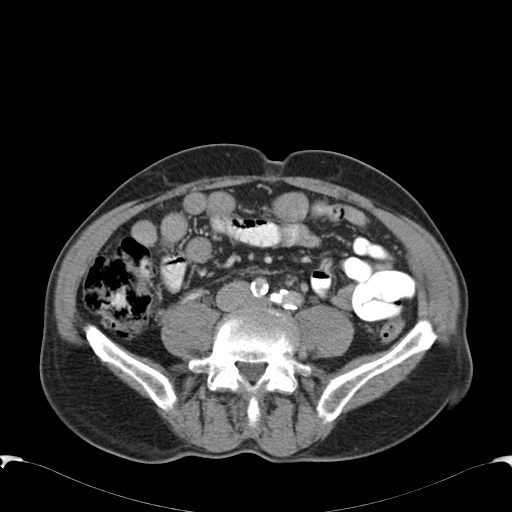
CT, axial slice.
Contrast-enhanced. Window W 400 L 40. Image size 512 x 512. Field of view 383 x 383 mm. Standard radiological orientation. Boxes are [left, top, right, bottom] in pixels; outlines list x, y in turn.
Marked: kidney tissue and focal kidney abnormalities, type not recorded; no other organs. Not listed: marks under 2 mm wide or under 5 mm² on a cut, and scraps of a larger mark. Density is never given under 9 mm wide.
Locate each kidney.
No kidney is on this slice, which lies roughly 3 cm below the level of the kidneys.
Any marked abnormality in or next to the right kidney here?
No.
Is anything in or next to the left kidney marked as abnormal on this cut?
No.